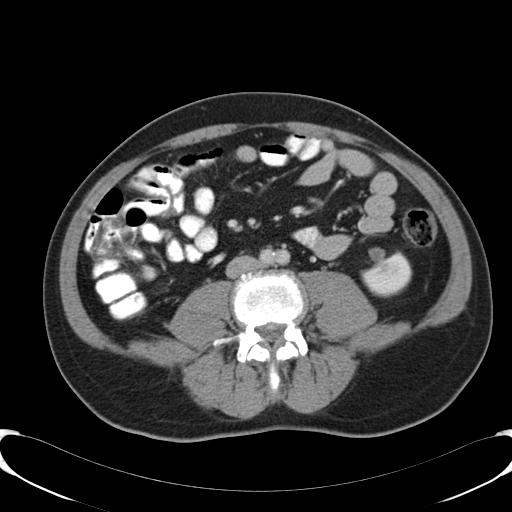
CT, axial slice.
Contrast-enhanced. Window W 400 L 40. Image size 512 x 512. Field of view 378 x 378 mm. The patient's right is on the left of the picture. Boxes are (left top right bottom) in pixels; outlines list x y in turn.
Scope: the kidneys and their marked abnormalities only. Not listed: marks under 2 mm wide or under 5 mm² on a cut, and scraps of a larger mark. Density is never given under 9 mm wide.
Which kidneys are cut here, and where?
The right kidney is not seen on this cut. Left kidney tissue: outline (394 253 401 253 408 260 410 269 412 270 412 275 410 276 408 284 404 289 396 294 379 295 374 293 364 282 363 272 370 270 378 263 378 261 385 257 386 259 387 257 392 256); the slice crosses its lower pole.
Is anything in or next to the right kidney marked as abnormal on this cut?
No.
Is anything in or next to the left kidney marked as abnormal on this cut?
Yes. Abnormality of the left kidney, anteromedial part, 1.3 x 1.0 cm, at (367 247 385 261); about 30 HU inside, lower than the kidney tissue beside it (about 100 HU).